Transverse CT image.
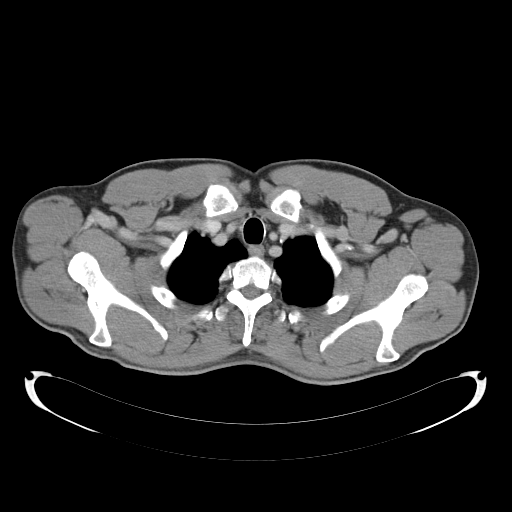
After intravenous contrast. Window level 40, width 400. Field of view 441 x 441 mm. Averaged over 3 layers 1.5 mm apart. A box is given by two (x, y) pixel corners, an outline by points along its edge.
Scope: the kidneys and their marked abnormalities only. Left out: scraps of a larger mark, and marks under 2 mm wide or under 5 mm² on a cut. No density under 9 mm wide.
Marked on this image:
This slice is about 27 cm above the level of the kidneys and shows no kidney.